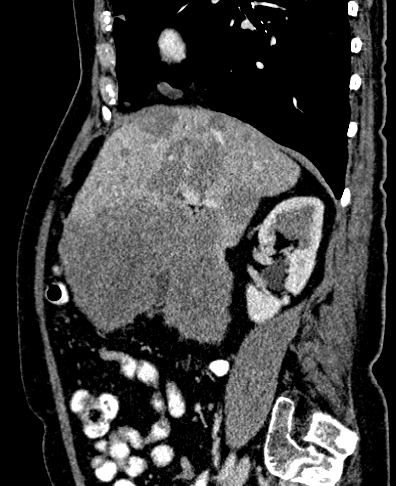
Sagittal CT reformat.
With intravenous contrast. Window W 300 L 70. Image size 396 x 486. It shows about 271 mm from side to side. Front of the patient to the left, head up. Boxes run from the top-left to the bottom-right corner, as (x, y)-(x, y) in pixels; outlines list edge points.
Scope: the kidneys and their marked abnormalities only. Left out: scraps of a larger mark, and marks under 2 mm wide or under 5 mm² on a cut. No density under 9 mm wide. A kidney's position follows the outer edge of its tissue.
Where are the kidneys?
Right kidney tissue: in two parts, outline (252, 287) (264, 294) (268, 294) (276, 297) (279, 311) (272, 318) (267, 320) (256, 320) (253, 319) (250, 316) (248, 311) (248, 296) (249, 295) (249, 288) and outline (294, 197) (315, 197) (323, 201) (324, 225) (321, 233) (320, 245) (316, 252) (314, 271) (311, 277) (300, 292) (288, 294) (286, 295) (289, 297) (289, 301) (282, 304) (281, 300) (285, 295) (285, 288) (287, 284) (287, 276) (289, 270) (288, 263) (293, 254) (294, 248) (298, 244) (300, 240) (296, 239) (292, 241) (282, 233) (278, 233) (276, 235) (276, 244) (266, 247) (260, 243) (258, 232) (265, 218) (278, 204).
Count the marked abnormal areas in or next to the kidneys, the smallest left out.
None.
No focal abnormality is recorded in the right kidney on this cut.